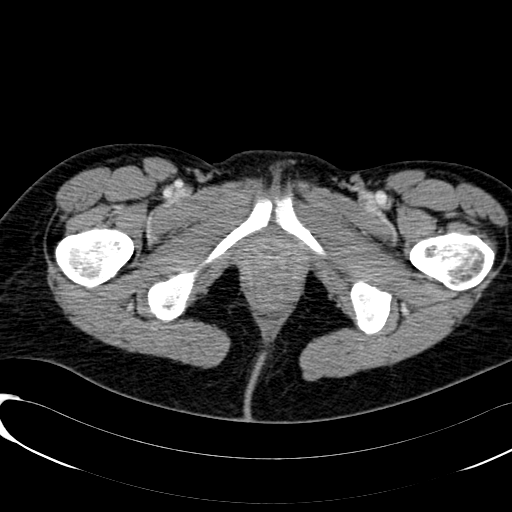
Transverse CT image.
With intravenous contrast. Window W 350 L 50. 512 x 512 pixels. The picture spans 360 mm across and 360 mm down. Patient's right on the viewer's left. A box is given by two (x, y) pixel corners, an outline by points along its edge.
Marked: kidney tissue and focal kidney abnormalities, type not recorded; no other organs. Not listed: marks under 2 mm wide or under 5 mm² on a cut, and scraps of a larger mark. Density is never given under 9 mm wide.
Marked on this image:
The slice lies below the level of the kidneys, by about 20 cm; no kidney tissue is cut.